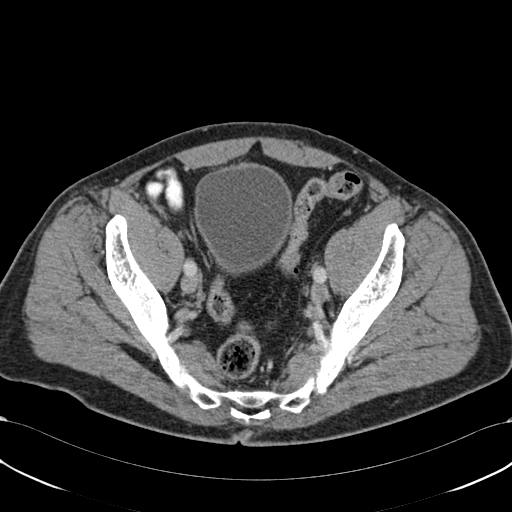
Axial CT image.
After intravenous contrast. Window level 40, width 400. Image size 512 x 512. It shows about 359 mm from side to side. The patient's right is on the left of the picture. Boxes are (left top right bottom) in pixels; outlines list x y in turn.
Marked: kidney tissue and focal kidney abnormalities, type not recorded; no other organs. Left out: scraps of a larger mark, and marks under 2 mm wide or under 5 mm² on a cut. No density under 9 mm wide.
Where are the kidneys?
This slice is roughly 10 cm below the level of the kidneys and shows no kidney.
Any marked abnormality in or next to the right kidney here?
No.
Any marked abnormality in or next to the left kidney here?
No.